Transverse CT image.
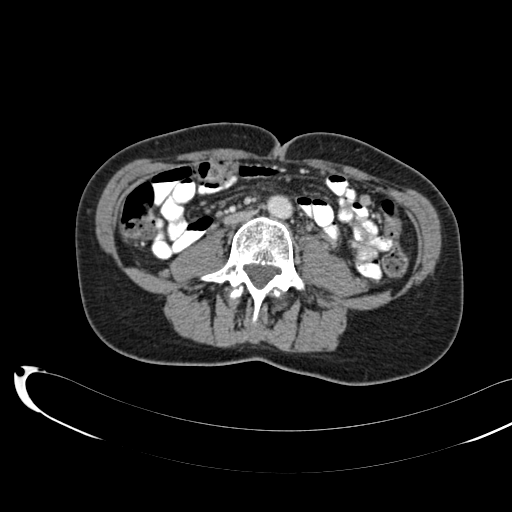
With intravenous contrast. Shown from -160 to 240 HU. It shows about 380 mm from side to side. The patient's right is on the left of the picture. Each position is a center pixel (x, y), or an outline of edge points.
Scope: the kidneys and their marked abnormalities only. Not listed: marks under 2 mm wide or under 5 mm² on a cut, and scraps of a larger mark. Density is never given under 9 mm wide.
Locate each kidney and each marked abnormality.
The slice lies below the level of the kidneys, by less than 3 cm; no kidney tissue is cut.